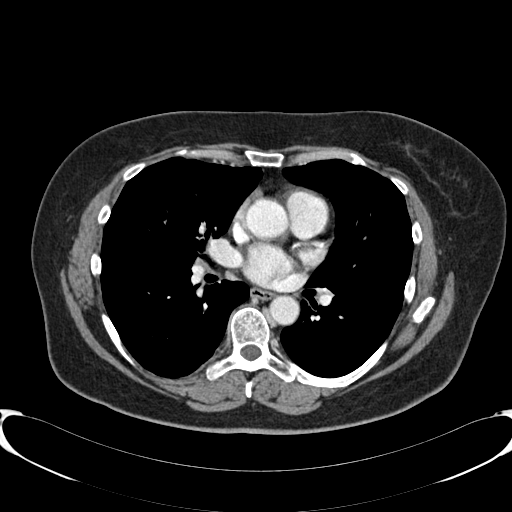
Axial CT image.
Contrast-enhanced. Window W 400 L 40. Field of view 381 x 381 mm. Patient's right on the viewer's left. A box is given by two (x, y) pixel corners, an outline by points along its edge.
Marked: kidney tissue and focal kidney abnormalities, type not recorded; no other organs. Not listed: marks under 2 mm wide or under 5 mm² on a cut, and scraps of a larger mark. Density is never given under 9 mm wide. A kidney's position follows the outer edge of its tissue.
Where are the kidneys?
The slice lies above the level of the kidneys, by roughly 14 cm; no kidney tissue is cut.
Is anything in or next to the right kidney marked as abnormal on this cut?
No.
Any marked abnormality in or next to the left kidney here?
No.